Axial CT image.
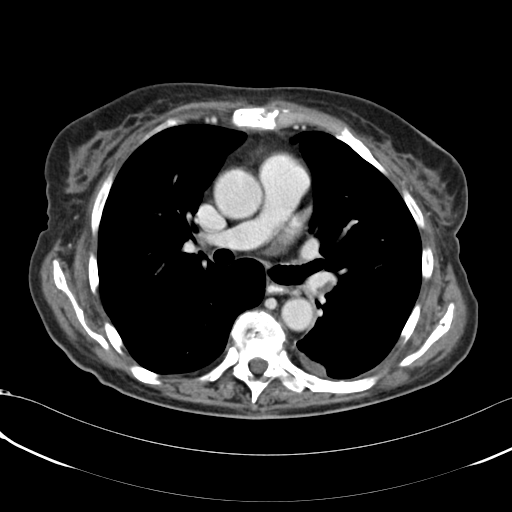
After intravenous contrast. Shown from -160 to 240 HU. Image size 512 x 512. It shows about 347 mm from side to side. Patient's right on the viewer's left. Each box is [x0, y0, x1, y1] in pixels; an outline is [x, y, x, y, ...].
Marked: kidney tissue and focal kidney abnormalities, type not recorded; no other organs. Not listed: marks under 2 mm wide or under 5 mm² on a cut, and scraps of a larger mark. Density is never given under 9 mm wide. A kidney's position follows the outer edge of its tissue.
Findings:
The slice lies above the level of the kidneys, by about 11 cm; no kidney tissue is cut.